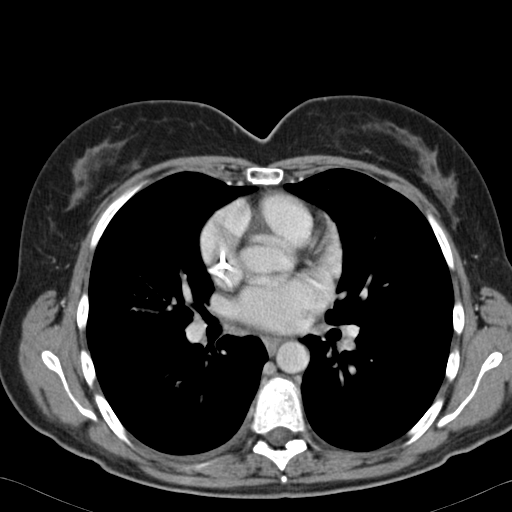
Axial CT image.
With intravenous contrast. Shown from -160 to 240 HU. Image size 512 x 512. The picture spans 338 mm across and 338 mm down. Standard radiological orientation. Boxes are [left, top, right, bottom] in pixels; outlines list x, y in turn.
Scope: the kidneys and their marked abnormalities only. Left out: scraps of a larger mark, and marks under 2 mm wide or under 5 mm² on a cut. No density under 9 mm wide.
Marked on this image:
This slice is roughly 11 cm above the level of the kidneys and shows no kidney.